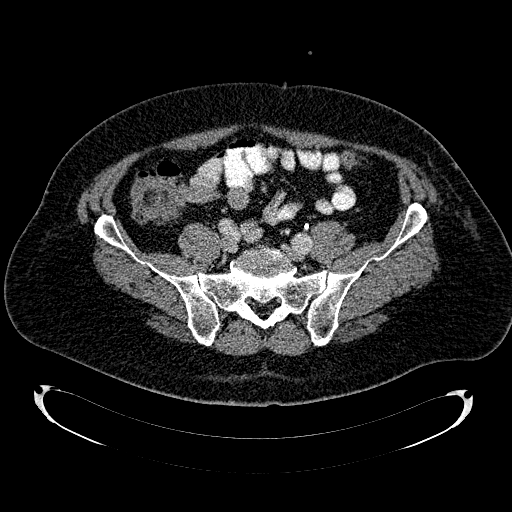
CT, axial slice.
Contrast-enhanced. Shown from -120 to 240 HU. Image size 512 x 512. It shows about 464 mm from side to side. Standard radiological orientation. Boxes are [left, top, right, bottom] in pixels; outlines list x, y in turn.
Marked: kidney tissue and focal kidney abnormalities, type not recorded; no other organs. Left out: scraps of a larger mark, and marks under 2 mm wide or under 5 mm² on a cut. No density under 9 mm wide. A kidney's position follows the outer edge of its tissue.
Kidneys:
No kidney is on this slice, which lies about 8 cm below the level of the kidneys.